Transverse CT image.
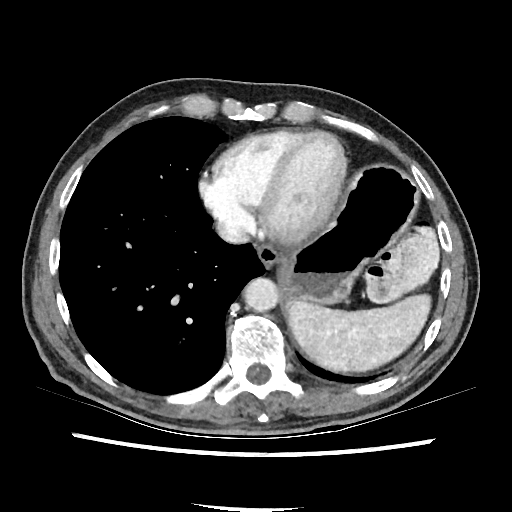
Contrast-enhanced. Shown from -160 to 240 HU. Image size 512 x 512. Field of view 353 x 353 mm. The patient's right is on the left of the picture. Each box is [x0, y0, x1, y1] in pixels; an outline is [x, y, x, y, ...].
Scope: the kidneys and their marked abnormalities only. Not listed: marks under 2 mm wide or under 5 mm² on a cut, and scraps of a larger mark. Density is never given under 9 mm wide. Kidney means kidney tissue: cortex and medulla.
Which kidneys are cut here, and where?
This slice is roughly 3 cm above the level of the kidneys and shows no kidney.
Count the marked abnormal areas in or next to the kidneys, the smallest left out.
None.